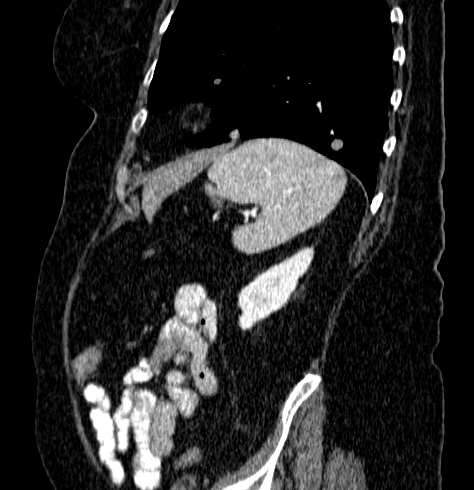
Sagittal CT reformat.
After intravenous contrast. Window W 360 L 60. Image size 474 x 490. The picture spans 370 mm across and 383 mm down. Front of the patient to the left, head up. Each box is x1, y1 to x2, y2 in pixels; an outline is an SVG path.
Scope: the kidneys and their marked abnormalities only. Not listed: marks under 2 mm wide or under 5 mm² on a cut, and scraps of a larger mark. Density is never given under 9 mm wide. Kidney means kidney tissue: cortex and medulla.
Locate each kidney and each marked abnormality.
The left renal parenchyma is at x1=236 y1=248 x2=316 y2=332.
No focal abnormality is marked in the left kidney on this image.